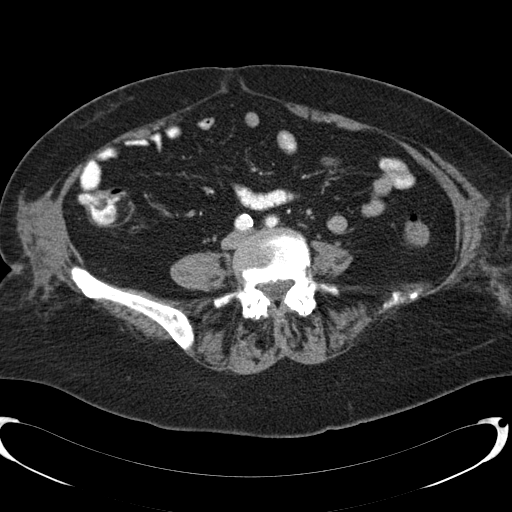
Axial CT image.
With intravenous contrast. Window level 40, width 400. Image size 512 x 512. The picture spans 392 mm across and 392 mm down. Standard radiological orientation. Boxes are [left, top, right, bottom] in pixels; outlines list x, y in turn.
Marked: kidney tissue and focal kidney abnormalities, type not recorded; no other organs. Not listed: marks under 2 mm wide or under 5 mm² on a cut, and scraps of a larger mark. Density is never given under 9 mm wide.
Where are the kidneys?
No kidney is on this slice, which lies about 4 cm below the level of the kidneys.
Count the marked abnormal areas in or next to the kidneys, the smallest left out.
None.